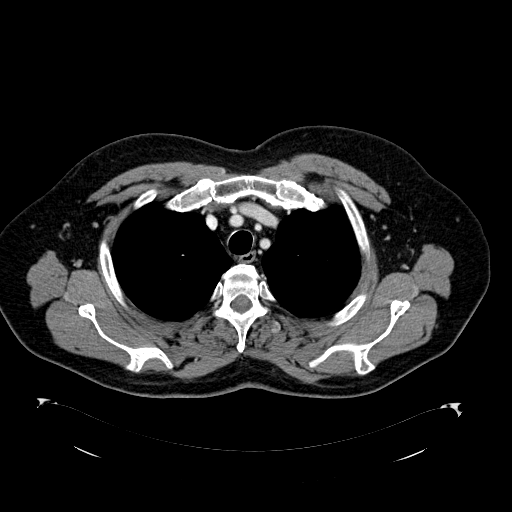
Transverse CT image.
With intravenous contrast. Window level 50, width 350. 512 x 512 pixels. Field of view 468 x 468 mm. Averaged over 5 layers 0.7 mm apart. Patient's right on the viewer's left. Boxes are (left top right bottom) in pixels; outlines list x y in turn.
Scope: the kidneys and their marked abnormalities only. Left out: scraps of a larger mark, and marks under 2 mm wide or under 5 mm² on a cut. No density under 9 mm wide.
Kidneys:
No kidney is on this slice, which lies about 22 cm above the level of the kidneys.